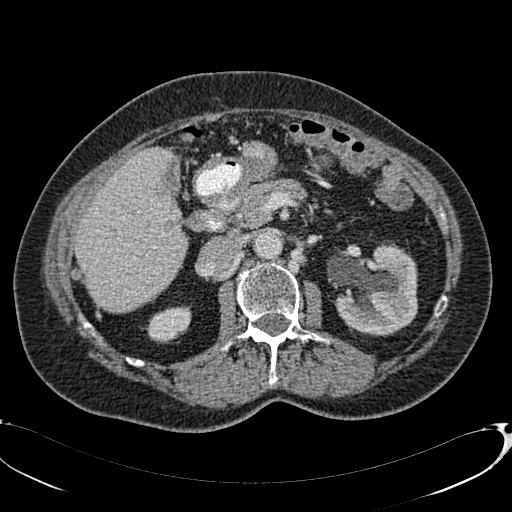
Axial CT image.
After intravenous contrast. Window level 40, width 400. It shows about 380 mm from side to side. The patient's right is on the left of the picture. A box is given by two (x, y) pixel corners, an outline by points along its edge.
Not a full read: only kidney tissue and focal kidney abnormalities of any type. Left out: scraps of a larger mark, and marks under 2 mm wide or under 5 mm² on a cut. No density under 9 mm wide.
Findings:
Right kidney tissue: outline (182, 307) (190, 310) (191, 321) (188, 327) (179, 332) (177, 335) (169, 340) (156, 340) (152, 338) (149, 332) (149, 323) (151, 318) (157, 314) (163, 314) (168, 310). Left kidney tissue: outline (382, 246) (395, 247) (412, 257) (416, 262) (418, 312) (416, 319) (414, 321) (408, 323) (406, 326) (396, 332) (389, 333) (386, 335) (372, 335) (361, 333) (364, 332) (360, 331) (359, 329) (351, 327) (350, 324) (339, 315) (339, 312) (336, 309) (336, 304) (339, 298) (353, 298) (355, 304) (365, 314) (374, 314) (375, 310) (373, 307) (373, 299) (377, 293) (395, 294) (397, 292) (397, 284) (395, 277) (392, 275) (391, 272) (385, 270) (379, 265) (374, 259) (375, 251); the slice crosses its interpolar region.
No focal abnormality is marked in either kidney on this image.